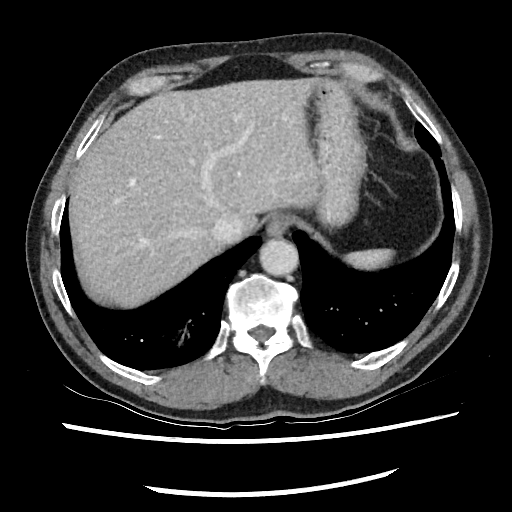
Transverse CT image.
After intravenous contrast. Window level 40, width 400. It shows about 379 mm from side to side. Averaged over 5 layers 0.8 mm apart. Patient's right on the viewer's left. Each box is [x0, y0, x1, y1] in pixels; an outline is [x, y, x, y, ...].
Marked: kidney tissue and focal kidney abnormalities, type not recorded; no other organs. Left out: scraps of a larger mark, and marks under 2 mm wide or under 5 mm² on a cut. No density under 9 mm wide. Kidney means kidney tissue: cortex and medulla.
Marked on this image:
The slice lies above the level of the kidneys, by roughly 5 cm; no kidney tissue is cut.